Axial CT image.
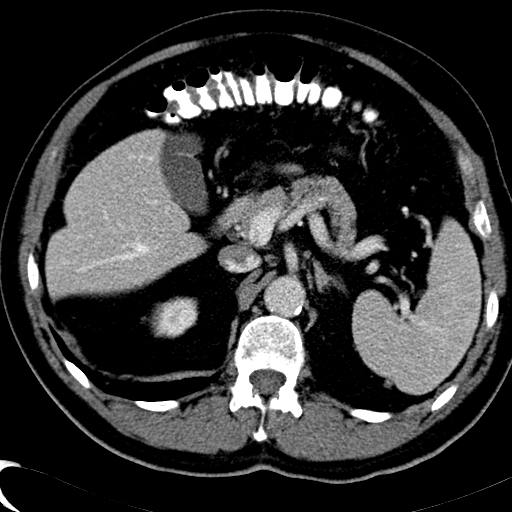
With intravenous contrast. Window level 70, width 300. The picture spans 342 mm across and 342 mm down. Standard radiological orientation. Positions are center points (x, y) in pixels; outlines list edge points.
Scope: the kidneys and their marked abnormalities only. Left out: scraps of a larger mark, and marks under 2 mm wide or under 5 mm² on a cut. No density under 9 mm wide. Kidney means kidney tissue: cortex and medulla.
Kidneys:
Right kidney tissue: outline (181, 298) (193, 299) (196, 302) (196, 310) (198, 311) (198, 316) (196, 317) (195, 323) (191, 325) (189, 328) (185, 329) (181, 334) (157, 334) (153, 323) (157, 310) (166, 302) (174, 301) (175, 299); the slice crosses its upper pole. The left kidney is not seen on this cut.
The right kidney shows no marked focal lesion here.